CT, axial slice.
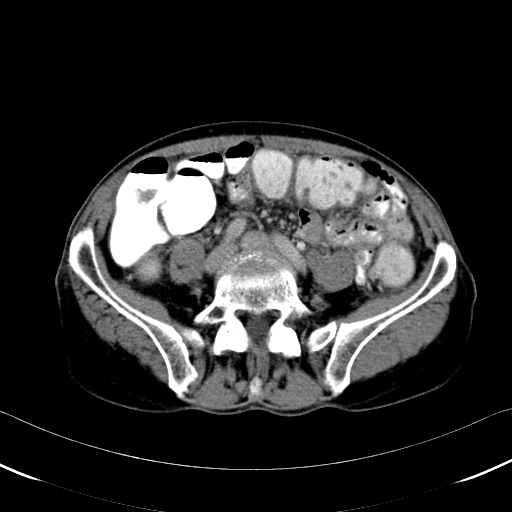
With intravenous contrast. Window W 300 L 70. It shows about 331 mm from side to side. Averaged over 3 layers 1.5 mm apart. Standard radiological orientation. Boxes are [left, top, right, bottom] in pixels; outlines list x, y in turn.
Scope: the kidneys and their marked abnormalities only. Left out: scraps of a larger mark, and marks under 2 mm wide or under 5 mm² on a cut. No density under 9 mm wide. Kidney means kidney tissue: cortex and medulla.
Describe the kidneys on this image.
The right renal parenchyma is at [137, 253, 164, 284], cut through its lower third. No left kidney on this image.
No focal abnormality is marked in the right kidney on this image.